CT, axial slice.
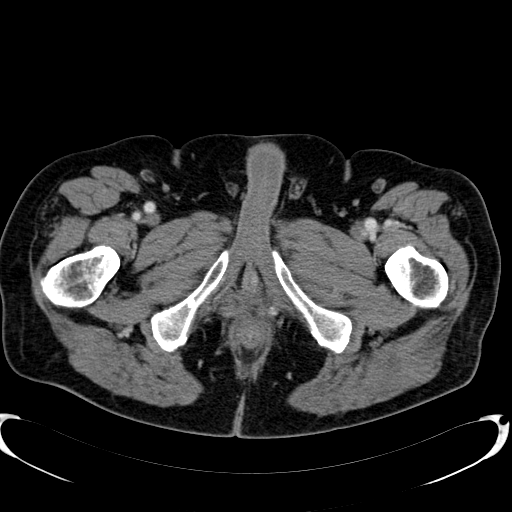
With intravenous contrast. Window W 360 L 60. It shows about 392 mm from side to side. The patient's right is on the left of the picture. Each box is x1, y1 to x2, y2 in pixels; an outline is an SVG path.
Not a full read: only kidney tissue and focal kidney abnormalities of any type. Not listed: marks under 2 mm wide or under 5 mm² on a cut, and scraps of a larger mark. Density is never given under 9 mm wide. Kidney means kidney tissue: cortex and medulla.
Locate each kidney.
No kidney is on this slice, which lies about 20 cm below the level of the kidneys.
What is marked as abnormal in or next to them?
None.